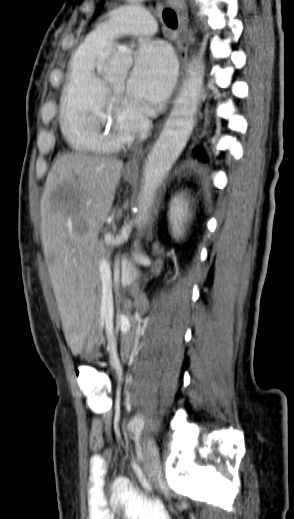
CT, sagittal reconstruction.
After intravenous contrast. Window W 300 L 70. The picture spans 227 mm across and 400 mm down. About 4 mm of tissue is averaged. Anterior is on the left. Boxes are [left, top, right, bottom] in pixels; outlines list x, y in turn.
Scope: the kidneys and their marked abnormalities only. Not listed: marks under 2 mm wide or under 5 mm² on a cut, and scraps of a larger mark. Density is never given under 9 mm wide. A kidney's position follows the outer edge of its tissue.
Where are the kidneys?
Left kidney tissue: outline [177, 192, 186, 193, 186, 201, 188, 203, 188, 214, 190, 218, 184, 222, 184, 233, 179, 237, 174, 237, 171, 233, 171, 217, 169, 213, 173, 210, 175, 194].
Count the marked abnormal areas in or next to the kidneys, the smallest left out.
None.
No focal abnormality is recorded in the left kidney on this cut.